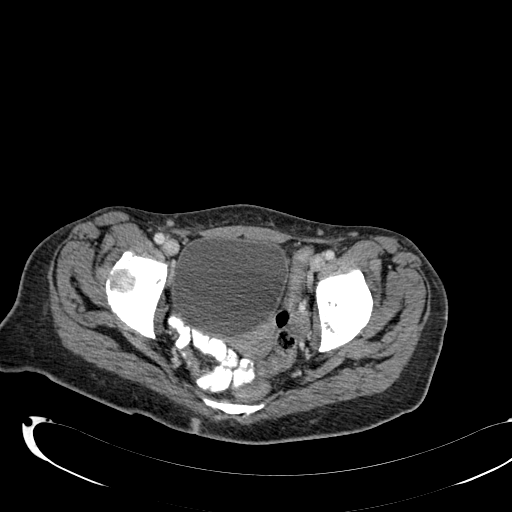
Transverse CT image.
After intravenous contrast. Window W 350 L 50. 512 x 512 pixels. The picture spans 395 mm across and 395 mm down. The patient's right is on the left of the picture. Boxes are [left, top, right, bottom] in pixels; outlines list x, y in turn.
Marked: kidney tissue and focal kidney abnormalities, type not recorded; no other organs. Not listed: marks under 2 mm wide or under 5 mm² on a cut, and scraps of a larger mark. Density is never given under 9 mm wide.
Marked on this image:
This slice is about 12 cm below the level of the kidneys and shows no kidney.